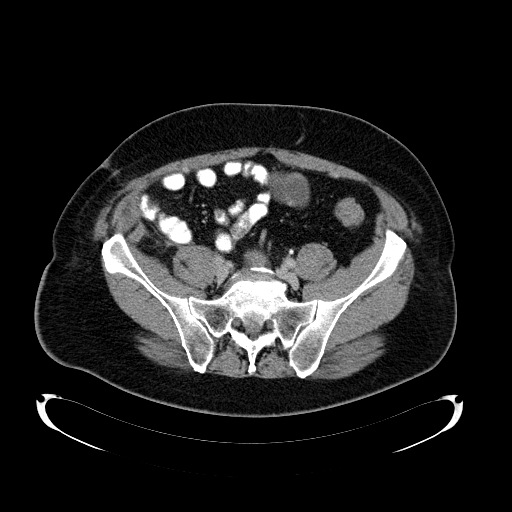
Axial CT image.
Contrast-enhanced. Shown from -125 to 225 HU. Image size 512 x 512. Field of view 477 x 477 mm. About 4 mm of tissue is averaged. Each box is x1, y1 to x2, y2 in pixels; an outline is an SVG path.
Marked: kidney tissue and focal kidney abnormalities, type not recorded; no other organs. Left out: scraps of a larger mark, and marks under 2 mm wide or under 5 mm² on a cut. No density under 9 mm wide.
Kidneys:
The slice lies below the level of the kidneys, by roughly 10 cm; no kidney tissue is cut.